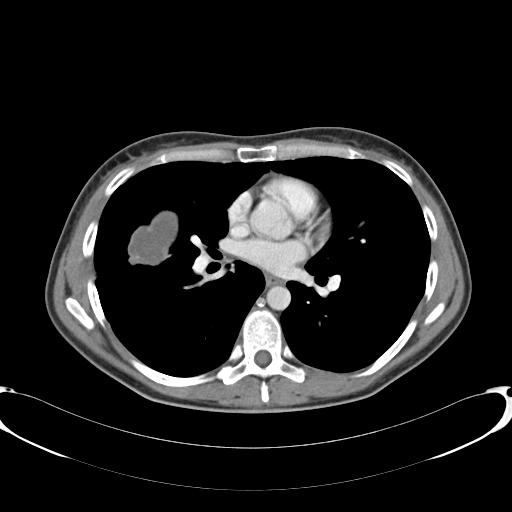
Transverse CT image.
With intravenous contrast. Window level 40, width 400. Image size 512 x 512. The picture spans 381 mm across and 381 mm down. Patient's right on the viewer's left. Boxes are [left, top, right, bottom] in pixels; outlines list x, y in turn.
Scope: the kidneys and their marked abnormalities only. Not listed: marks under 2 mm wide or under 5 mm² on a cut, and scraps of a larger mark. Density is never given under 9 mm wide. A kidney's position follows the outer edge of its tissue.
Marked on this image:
No kidney is on this slice, which lies about 11 cm above the level of the kidneys.